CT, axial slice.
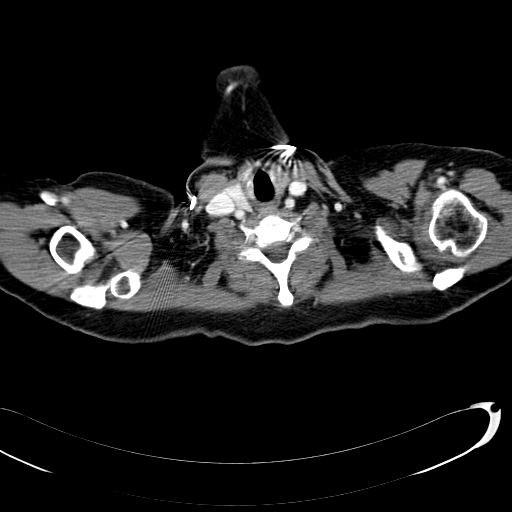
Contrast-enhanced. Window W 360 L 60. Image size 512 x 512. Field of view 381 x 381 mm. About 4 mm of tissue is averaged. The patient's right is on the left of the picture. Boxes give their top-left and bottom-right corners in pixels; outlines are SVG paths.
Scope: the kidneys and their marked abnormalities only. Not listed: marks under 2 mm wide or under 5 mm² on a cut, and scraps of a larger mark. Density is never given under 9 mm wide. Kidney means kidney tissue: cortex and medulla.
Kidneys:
This slice is roughly 29 cm above the level of the kidneys and shows no kidney.